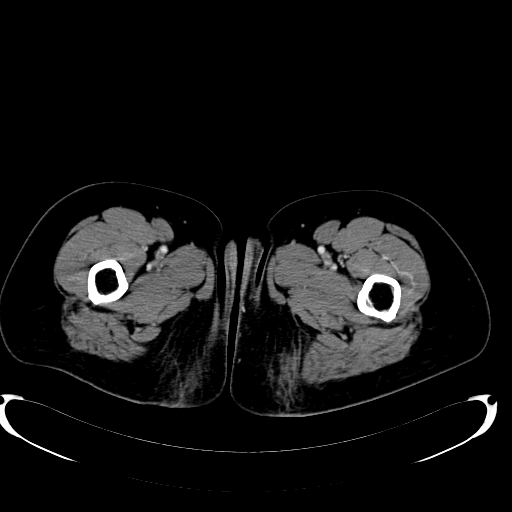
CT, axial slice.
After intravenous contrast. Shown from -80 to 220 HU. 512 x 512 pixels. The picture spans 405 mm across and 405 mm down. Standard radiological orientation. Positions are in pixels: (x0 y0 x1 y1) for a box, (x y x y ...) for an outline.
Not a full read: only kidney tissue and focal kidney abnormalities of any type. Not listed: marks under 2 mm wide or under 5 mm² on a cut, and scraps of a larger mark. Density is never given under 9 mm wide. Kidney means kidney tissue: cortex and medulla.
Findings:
No kidney is on this slice, which lies about 26 cm below the level of the kidney.